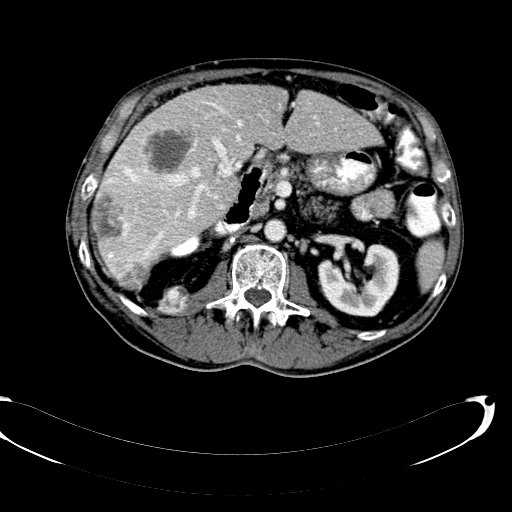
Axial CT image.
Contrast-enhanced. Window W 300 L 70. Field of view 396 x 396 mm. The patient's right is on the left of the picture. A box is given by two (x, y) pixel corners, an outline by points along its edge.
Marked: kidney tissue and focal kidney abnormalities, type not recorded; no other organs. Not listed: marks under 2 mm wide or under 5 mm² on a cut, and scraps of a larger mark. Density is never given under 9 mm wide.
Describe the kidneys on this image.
The right renal fossa holds no kidney. Left kidney (317, 242)-(402, 319), cut through its interpolar region.
No lesion is recorded in the left kidney on this cut.